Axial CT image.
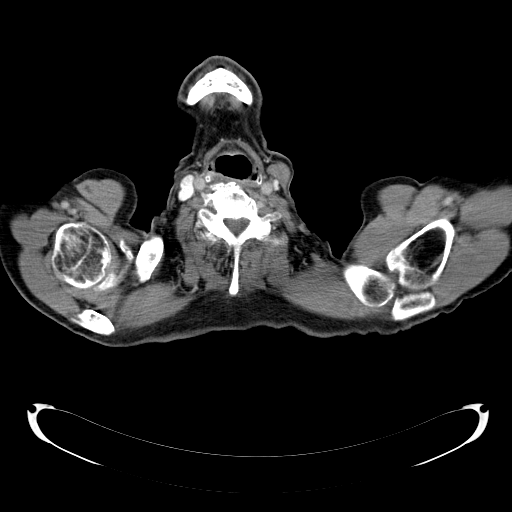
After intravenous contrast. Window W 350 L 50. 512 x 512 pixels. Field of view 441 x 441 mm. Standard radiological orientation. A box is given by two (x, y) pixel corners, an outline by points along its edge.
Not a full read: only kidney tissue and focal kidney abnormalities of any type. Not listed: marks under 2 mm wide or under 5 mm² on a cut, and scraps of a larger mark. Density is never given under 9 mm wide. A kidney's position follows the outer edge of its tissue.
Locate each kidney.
The slice lies above the level of the kidneys, by roughly 29 cm; no kidney tissue is cut.
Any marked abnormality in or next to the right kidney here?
No.
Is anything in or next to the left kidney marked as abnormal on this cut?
No.